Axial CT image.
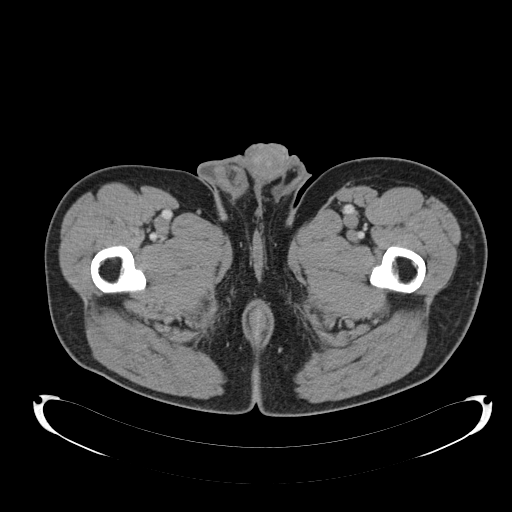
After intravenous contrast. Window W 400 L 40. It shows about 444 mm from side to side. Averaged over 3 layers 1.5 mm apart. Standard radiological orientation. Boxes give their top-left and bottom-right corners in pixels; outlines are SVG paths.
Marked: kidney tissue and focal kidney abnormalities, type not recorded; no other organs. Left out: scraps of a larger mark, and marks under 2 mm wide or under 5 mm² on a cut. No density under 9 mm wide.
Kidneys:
No kidney is on this slice, which lies roughly 25 cm below the level of the kidneys.